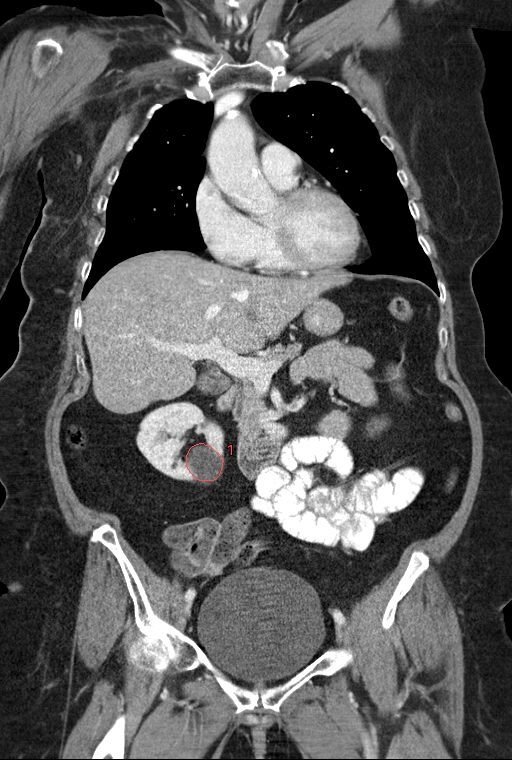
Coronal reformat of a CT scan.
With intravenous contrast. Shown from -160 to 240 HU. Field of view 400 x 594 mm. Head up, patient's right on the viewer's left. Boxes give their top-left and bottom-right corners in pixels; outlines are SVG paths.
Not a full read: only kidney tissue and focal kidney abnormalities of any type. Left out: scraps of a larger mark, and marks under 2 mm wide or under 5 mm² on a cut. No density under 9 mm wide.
Right kidney tissue: outline M177 403H190L196 406L203 413L205 421L219 428L224 436L223 461L221 458L211 449L205 447L207 437L206 432L203 430V425L193 424L190 428L186 430L175 431L168 437L167 440L170 446L176 452L177 456L181 460L188 459V465L195 475V480L175 479L157 470L154 465L147 460L137 443V437L143 421L149 415L162 407Z. No left kidney on this image.
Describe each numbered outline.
1. The right kidney has a focal lesion of 29 by 25 mm, medial part, mean about 10 HU, close to water in density, lower than the kidney tissue beside it (about 140 HU).